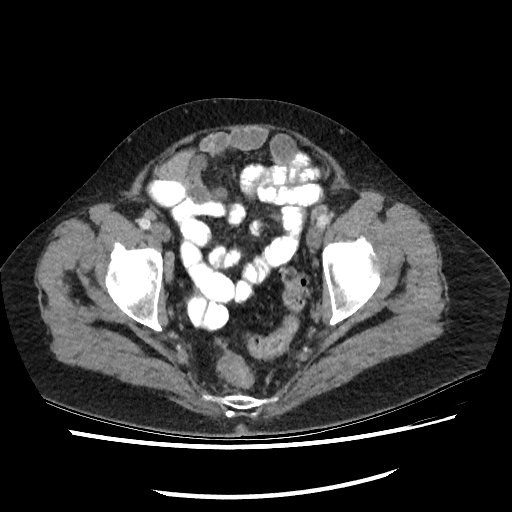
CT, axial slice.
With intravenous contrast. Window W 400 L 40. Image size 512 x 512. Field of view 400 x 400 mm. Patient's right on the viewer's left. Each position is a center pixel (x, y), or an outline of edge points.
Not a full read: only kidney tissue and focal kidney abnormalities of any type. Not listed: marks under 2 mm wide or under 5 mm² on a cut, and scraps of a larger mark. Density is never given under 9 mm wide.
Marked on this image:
No kidney is on this slice, which lies roughly 12 cm below the level of the kidneys.